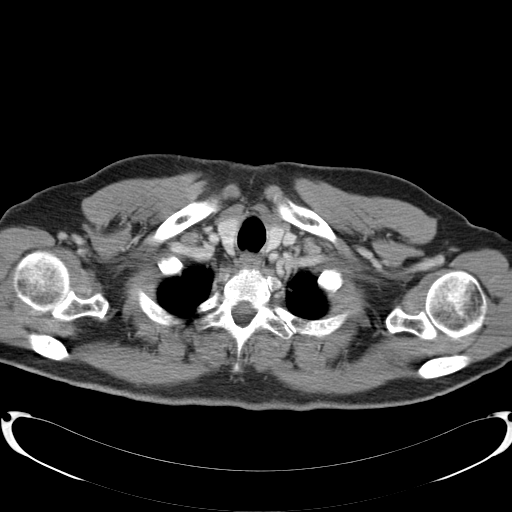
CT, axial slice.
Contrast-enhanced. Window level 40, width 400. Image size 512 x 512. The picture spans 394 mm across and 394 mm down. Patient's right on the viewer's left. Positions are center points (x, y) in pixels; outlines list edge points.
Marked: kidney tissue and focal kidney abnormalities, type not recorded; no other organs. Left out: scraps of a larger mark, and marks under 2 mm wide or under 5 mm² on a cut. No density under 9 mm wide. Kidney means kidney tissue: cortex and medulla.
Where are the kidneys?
No kidney is on this slice, which lies roughly 25 cm above the level of the kidneys.
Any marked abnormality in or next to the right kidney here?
No.
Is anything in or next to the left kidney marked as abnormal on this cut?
No.